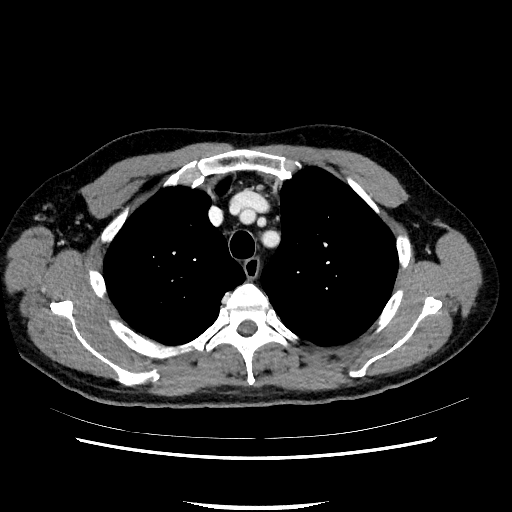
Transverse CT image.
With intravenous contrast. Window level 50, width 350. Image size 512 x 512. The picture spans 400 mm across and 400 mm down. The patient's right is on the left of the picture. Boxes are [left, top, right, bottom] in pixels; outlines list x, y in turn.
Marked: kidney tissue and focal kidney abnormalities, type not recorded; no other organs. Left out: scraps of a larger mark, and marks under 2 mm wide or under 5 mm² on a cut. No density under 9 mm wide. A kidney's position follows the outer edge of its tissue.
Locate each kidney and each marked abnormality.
No kidney is on this slice, which lies roughly 21 cm above the level of the kidneys.